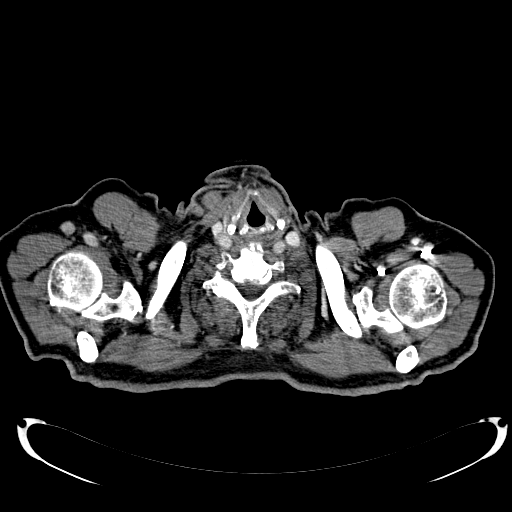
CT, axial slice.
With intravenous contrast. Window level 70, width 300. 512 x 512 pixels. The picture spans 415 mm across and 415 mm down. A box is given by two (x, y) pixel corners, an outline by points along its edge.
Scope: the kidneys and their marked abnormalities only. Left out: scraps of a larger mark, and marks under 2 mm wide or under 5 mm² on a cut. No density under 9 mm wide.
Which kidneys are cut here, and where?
This slice is roughly 32 cm above the level of the kidneys and shows no kidney.
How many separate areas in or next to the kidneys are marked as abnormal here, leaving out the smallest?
None.